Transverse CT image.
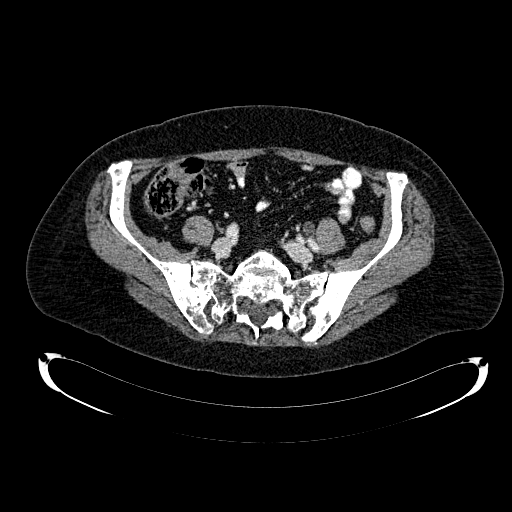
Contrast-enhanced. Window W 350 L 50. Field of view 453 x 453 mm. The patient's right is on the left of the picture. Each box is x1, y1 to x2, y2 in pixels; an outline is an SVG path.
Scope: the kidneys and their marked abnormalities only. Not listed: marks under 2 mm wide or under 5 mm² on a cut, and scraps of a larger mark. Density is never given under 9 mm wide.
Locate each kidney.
This slice is roughly 6 cm below the level of the kidneys and shows no kidney.
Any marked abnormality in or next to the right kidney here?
No.
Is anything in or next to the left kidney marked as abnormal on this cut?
No.